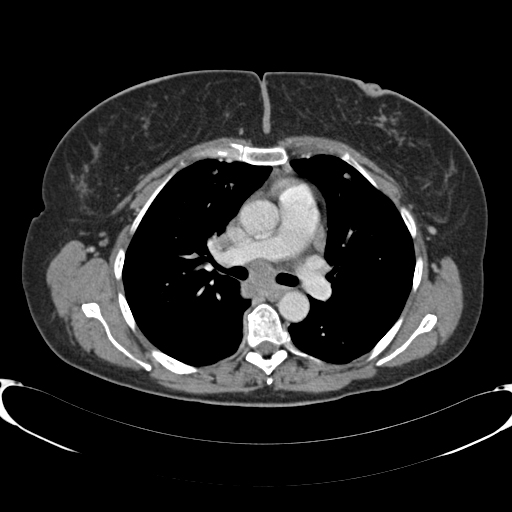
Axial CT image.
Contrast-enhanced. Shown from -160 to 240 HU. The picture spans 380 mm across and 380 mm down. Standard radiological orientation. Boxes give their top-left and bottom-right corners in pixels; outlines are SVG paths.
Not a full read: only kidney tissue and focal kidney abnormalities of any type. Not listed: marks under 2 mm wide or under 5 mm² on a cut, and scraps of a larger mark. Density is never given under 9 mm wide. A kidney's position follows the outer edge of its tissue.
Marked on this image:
The slice lies above the level of the kidneys, by roughly 12 cm; no kidney tissue is cut.